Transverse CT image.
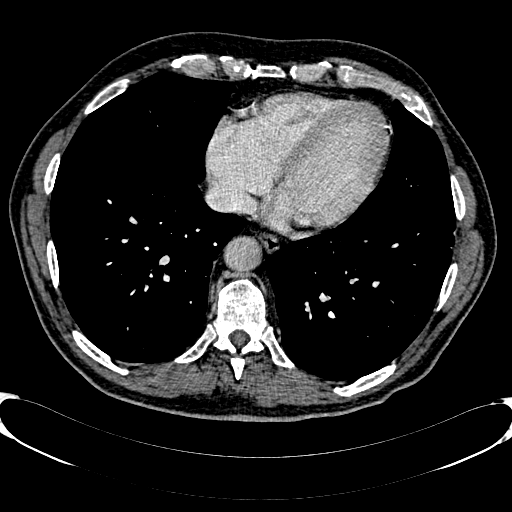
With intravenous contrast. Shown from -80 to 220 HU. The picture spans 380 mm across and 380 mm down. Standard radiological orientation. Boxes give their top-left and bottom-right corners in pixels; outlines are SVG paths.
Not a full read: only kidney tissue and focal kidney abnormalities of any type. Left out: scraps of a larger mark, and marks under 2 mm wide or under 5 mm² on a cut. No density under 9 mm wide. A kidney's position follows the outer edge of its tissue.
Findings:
No kidney is on this slice, which lies roughly 8 cm above the level of the kidneys.